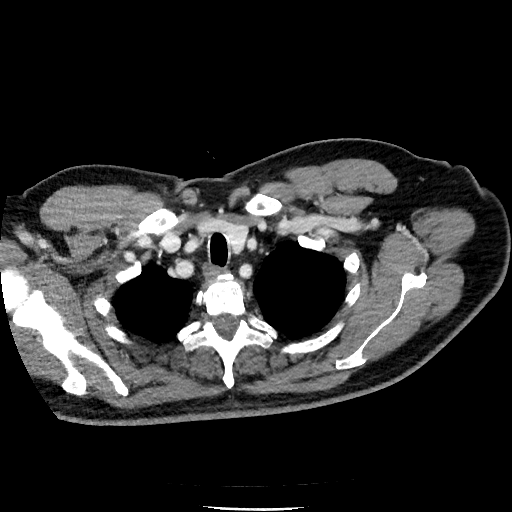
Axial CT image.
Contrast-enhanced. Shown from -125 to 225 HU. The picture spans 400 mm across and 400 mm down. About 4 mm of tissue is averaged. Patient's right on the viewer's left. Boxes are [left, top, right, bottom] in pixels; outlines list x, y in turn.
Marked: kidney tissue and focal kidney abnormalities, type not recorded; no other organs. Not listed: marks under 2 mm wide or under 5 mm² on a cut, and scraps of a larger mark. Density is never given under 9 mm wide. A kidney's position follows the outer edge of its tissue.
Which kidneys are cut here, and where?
This slice is about 22 cm above the level of the kidney and shows no kidney.
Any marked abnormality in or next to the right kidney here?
No.
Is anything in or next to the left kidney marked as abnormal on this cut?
No.